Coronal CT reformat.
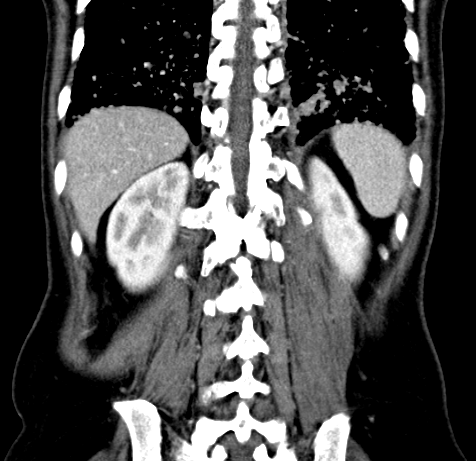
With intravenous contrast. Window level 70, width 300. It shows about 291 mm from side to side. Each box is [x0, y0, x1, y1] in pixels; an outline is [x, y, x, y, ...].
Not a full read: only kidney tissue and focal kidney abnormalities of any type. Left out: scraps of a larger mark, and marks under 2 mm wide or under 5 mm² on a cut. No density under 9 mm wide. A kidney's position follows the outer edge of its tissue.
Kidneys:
Right kidney tissue: [104, 160, 192, 292]. The left renal parenchyma is at [307, 157, 372, 286].
No lesion is recorded in the right kidney on this cut.